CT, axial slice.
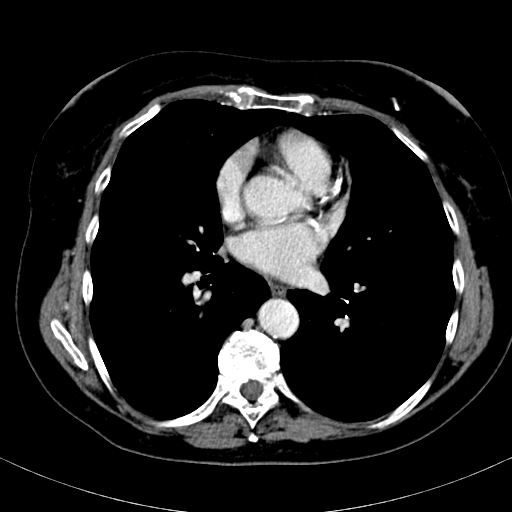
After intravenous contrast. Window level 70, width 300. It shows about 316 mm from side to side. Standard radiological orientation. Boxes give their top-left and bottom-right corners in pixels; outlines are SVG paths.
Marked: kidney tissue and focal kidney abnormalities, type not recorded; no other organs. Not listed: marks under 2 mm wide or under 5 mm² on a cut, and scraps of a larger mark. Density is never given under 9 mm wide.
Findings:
This slice is about 6 cm above the level of the kidneys and shows no kidney.